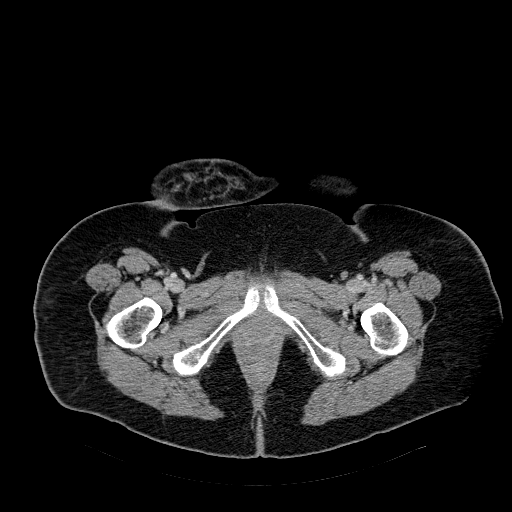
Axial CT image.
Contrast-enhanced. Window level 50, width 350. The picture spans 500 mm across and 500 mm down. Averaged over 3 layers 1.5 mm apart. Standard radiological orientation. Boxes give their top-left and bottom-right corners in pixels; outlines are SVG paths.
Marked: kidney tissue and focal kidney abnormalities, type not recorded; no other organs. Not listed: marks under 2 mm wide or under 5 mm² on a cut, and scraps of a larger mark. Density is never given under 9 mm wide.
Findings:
No kidney is on this slice, which lies about 26 cm below the level of the kidneys.